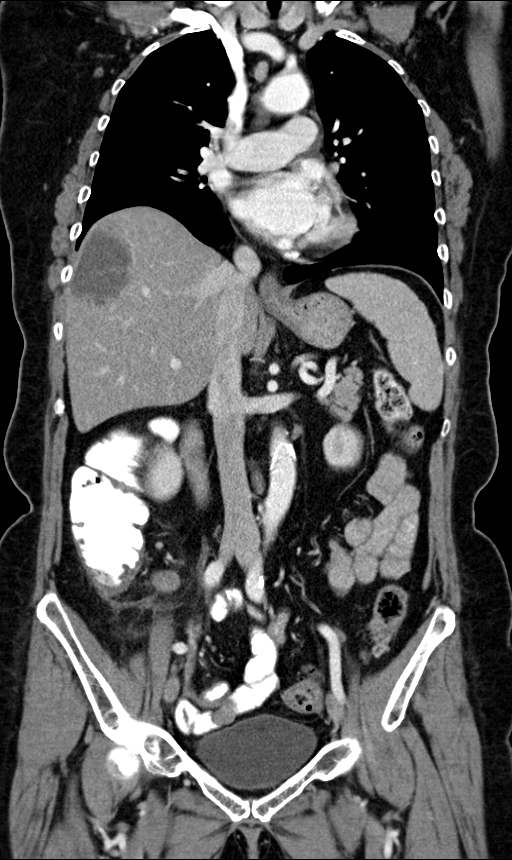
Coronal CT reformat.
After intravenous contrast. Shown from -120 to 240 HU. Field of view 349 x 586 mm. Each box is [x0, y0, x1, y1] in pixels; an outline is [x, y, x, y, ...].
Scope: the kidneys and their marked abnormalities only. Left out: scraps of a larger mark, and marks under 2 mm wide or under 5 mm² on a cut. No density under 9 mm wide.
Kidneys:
Right kidney tissue: [144, 444, 184, 502]. Left kidney tissue: [321, 422, 364, 471].
No focal lesion is recorded in either kidney on this cut.